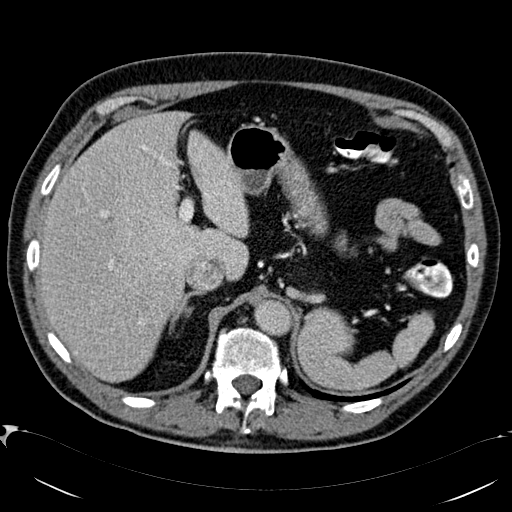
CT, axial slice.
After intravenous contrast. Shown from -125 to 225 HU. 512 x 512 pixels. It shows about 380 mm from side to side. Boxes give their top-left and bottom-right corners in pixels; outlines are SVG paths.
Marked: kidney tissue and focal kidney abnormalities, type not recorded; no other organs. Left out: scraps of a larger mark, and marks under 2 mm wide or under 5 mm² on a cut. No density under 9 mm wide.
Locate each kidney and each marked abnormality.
The slice lies above the level of the kidney, by less than 3 cm; no kidney tissue is cut.